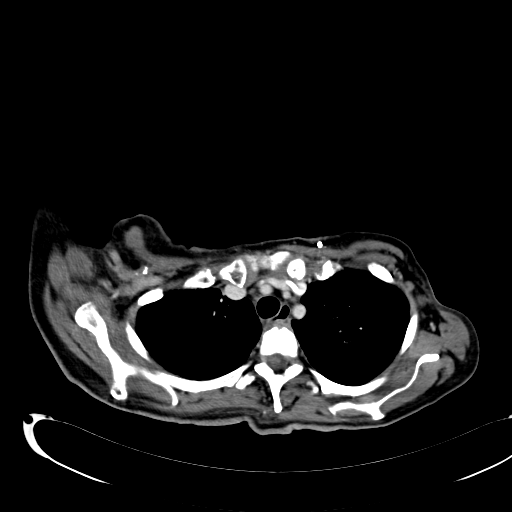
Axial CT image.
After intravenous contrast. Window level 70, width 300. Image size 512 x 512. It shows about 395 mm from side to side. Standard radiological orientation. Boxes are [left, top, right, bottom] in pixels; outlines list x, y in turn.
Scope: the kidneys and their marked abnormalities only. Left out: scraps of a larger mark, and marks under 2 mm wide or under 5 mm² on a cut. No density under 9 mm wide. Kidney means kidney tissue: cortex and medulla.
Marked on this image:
The slice lies above the level of the kidneys, by roughly 18 cm; no kidney tissue is cut.